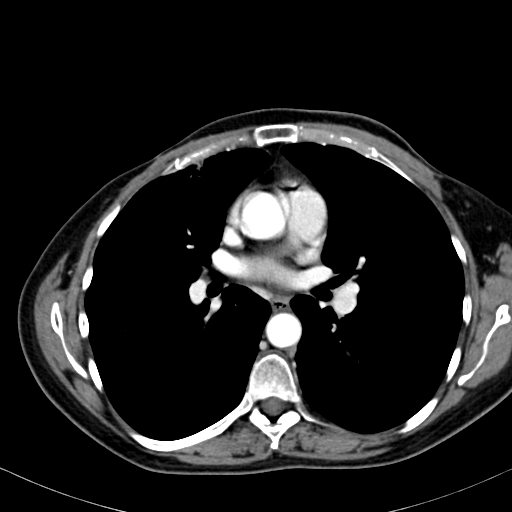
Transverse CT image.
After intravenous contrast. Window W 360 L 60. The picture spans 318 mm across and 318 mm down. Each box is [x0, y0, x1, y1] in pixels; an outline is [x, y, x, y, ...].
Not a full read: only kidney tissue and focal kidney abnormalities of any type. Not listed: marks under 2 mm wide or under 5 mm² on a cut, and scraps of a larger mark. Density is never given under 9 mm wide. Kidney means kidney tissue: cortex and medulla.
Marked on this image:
This slice is roughly 13 cm above the level of the kidneys and shows no kidney.